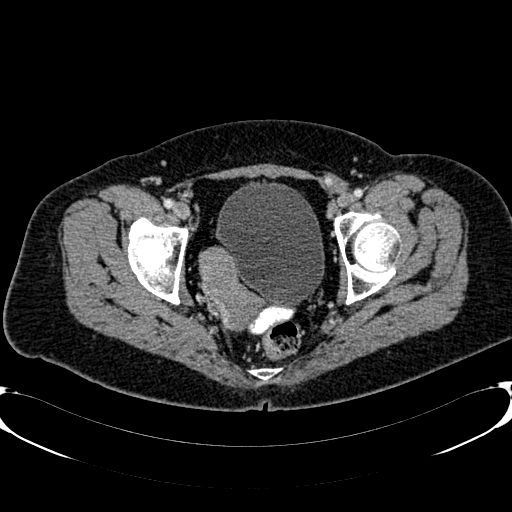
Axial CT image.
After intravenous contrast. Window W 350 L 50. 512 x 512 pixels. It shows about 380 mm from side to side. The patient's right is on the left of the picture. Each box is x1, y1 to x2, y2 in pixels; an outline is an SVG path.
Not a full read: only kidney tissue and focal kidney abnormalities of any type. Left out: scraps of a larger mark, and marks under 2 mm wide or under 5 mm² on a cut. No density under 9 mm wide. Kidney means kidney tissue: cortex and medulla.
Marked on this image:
This slice is roughly 13 cm below the level of the kidney and shows no kidney.